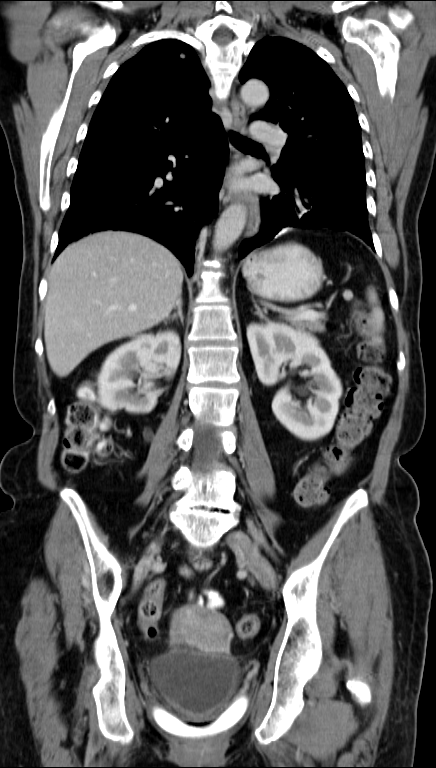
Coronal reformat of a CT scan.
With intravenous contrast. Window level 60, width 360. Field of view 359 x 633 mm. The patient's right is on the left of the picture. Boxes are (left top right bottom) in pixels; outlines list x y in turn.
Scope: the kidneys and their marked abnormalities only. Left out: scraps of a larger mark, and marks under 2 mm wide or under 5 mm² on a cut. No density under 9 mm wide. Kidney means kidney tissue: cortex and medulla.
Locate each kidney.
Right kidney tissue: outline (162 332 173 332 178 336 180 359 176 369 171 374 167 373 169 370 165 366 161 365 158 361 157 361 147 368 152 372 152 375 149 378 149 381 151 383 151 388 156 396 156 403 154 408 148 413 129 413 124 409 112 412 106 409 101 404 100 401 99 387 99 375 106 359 122 344 125 344 134 338 144 334 155 335 157 333). Left kidney tissue: outline (268 322 281 322 314 336 325 351 331 362 333 370 340 380 342 386 342 395 338 402 338 413 336 419 331 430 319 439 304 440 297 437 281 424 272 410 272 402 275 395 278 391 282 389 285 389 291 394 292 397 299 403 301 409 307 408 308 402 314 398 315 388 312 383 312 378 304 373 309 368 308 367 301 362 285 360 280 368 280 379 275 384 266 386 259 380 256 367 253 362 251 349 248 343 247 329 249 325 264 325).
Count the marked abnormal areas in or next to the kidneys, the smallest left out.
None.
No abnormality is recorded in either kidney on this cut.